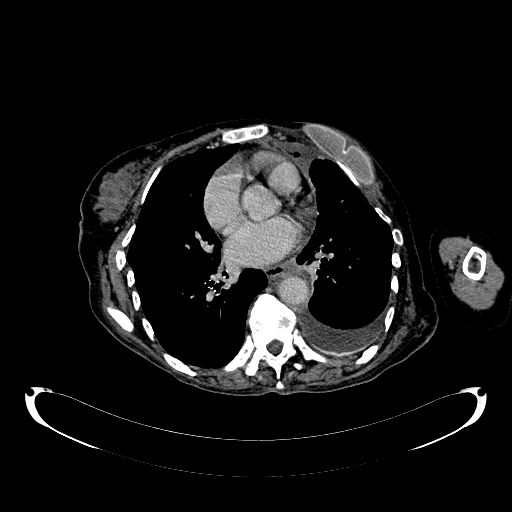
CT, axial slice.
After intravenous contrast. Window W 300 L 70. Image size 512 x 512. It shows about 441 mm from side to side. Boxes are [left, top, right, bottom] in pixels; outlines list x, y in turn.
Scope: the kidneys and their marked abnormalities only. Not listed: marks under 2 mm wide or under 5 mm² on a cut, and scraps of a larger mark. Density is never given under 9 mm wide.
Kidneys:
This slice is about 8 cm above the level of the kidneys and shows no kidney.